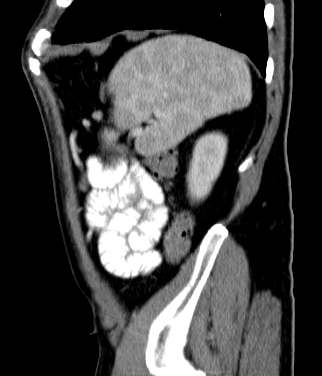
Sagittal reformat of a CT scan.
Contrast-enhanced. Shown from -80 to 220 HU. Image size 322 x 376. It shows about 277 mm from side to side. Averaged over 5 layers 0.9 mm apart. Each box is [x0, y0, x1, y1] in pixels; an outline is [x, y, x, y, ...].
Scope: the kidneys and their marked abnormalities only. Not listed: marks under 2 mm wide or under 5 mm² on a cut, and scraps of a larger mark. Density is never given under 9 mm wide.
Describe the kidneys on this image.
Left kidney tissue: outline [212, 132, 220, 132, 224, 134, 227, 138, 228, 148, 225, 163, 221, 170, 219, 178, 214, 184, 210, 194, 201, 202, 191, 202, 188, 194, 186, 178, 189, 170, 193, 148, 197, 140, 201, 136].
The left kidney shows no marked lesion here.